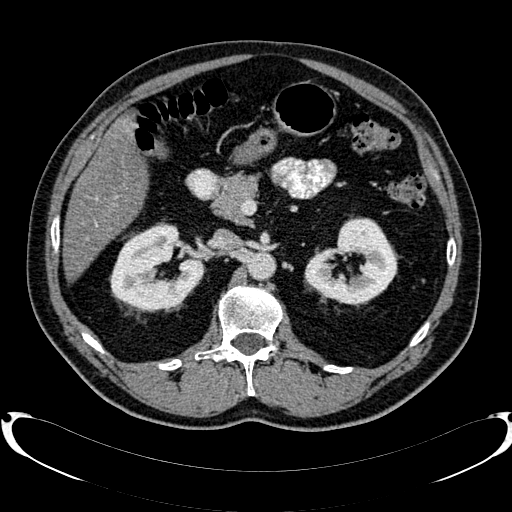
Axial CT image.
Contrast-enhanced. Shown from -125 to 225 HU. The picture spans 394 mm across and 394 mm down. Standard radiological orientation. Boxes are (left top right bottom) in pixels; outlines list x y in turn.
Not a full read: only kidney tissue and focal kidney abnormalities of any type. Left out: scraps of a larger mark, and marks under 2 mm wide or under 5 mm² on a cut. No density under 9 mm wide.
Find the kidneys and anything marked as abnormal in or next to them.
Right kidney tissue: outline (157 225 174 226 178 231 178 245 175 248 172 257 169 261 161 262 156 268 152 270 151 276 147 279 147 280 150 284 149 284 163 284 167 280 172 280 176 278 181 273 180 264 188 260 201 261 204 265 204 274 202 279 193 288 186 299 180 304 158 311 148 311 119 299 114 293 111 286 111 275 118 256 125 244 136 235); the slice crosses its interpolar region. Left kidney tissue: outline (350 220 374 221 382 230 397 260 397 273 385 290 378 297 358 305 347 305 341 301 334 300 325 295 315 292 307 281 305 275 306 266 315 256 326 250 332 249 334 252 326 260 326 264 330 267 330 274 332 277 340 280 341 283 342 280 347 282 353 281 361 276 362 270 365 266 365 259 360 254 354 251 350 250 340 252 338 247 339 230 343 224).
The left kidney shows no marked focal abnormality here.